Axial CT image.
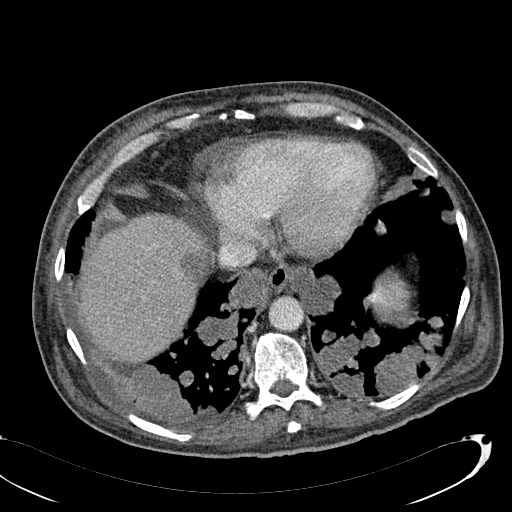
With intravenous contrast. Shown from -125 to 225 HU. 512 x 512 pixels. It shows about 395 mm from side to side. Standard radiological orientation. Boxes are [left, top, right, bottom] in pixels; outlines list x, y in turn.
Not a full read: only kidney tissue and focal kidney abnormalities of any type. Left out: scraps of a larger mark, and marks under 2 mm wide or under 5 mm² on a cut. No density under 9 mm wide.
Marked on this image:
No kidney is on this slice, which lies roughly 5 cm above the level of the kidneys.